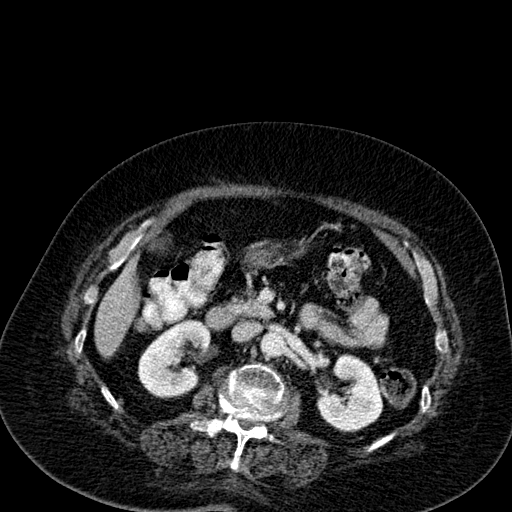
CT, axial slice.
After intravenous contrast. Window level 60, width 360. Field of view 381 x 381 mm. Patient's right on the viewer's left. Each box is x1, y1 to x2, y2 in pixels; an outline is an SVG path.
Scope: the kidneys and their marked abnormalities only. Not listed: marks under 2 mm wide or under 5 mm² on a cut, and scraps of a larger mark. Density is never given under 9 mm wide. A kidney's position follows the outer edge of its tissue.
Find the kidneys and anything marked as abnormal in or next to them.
The right renal parenchyma is at x1=136 y1=319 x2=210 y2=400, cut through its middle third. The left renal parenchyma is at x1=315 y1=354 x2=384 y2=433, cut through its middle third.
No focal abnormality is marked in either kidney on this image.